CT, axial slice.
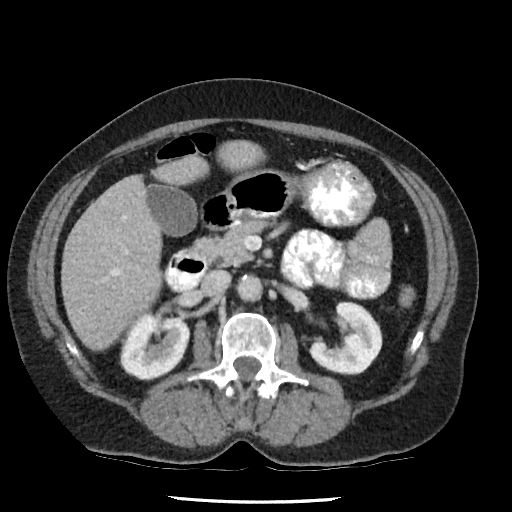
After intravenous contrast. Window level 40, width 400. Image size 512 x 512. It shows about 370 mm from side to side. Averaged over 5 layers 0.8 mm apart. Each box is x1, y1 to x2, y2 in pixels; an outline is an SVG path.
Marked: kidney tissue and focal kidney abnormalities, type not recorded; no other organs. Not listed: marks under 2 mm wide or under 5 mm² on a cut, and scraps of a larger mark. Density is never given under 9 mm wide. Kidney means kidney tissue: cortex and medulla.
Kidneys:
Right kidney tissue: outline M145 316L152 317L153 319H160L155 321L156 327H162L163 322L165 321L181 320L189 330V339L186 348L176 366L170 369L168 373H165L153 379H140L138 376L129 373L123 367L122 364L123 347L126 343L128 333Z; the slice crosses its upper pole. Left kidney tissue: outline M342 303H352L363 308L378 327L382 336V345L379 352L366 368L360 372L354 373L357 374H345L348 373L338 372L336 370L326 368L316 362L312 357L311 353L313 344L316 343H324V346L330 352L343 350L347 346L345 337H348L356 333L352 324L349 321H345L337 311V305Z, cut through its mid portion.
No focal abnormality is recorded in either kidney on this cut.